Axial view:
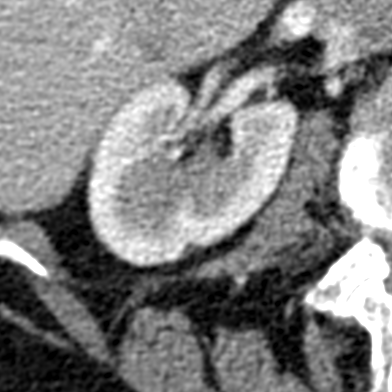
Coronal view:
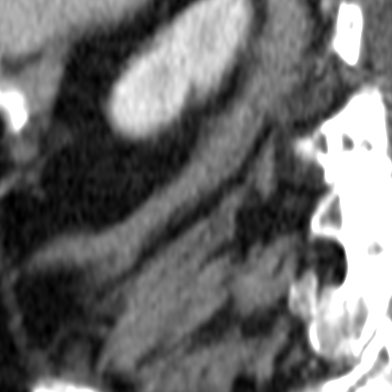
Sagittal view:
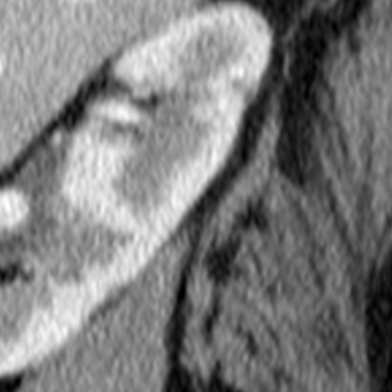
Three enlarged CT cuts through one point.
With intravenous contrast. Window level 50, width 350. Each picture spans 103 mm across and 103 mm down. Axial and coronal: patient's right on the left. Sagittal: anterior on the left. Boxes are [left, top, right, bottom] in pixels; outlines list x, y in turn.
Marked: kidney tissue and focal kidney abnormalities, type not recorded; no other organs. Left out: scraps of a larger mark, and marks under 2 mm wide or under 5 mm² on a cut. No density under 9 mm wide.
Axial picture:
Right kidney tissue: [84, 73, 301, 268].
6 x 4 mm focal abnormality of the right kidney, posterior part, at [176, 241, 204, 261].
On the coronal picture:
The right renal parenchyma is at [104, 0, 257, 141].
Focal abnormality of the right kidney, at [182, 86, 201, 106]; under 5 mm on this cut.
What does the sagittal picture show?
Right kidney tissue: [0, 1, 275, 380].
The right kidney has a focal abnormality of 6 x 4 mm, posterior upper pole, at [235, 85, 259, 106].
Axial [176, 241, 204, 261], coronal [182, 86, 201, 106] and sagittal [235, 85, 259, 106] show the same focal abnormality: right kidney, posterior upper pole, 6 mm wide, 5 mm deep and 4 mm tall on these cuts.